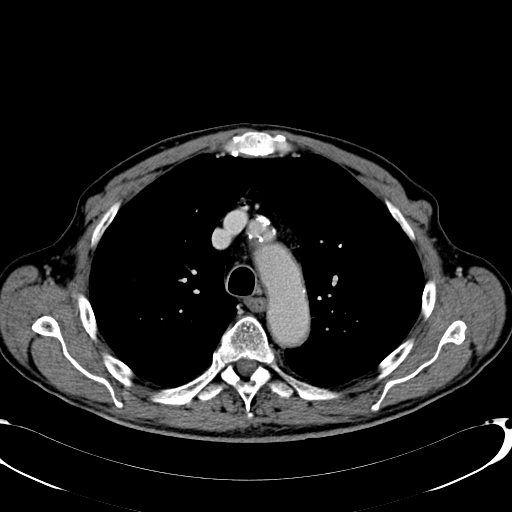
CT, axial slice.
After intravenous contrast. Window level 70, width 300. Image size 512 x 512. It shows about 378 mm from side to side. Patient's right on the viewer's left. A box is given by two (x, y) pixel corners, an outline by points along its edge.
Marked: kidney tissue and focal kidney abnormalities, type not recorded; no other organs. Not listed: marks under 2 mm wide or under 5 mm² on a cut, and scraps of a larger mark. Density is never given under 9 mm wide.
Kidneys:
No kidney is on this slice, which lies about 23 cm above the level of the kidneys.